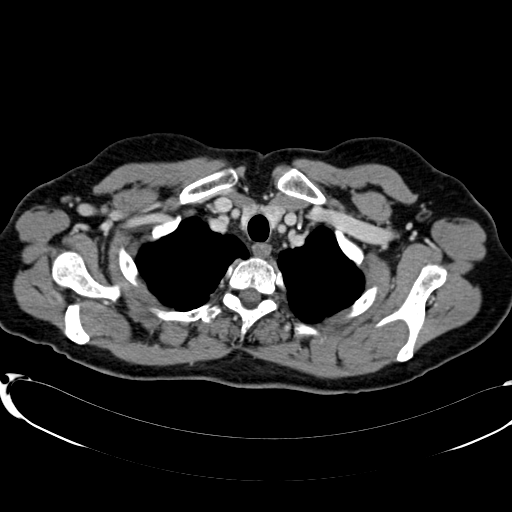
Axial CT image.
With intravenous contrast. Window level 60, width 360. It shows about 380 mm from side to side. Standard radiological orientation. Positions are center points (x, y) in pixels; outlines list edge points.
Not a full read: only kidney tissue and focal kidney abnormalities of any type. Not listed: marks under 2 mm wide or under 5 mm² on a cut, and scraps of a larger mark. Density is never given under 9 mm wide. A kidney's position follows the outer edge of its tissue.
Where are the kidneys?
This slice is roughly 27 cm above the level of the kidneys and shows no kidney.
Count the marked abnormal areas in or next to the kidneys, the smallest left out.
None.